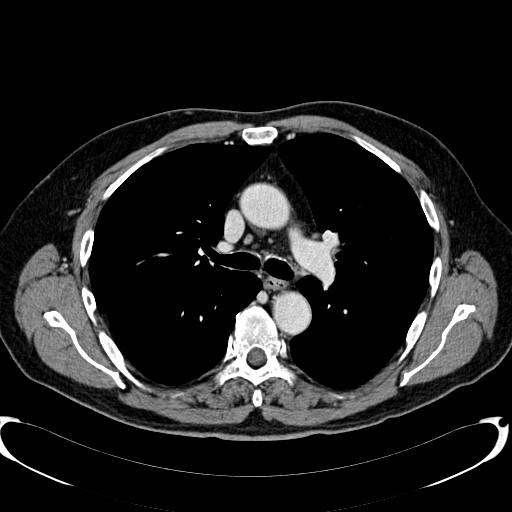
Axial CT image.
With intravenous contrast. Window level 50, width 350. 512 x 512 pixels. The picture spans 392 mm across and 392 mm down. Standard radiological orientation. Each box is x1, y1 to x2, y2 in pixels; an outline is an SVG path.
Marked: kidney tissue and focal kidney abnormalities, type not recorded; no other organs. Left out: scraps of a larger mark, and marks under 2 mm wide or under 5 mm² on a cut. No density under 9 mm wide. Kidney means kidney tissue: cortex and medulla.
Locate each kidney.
No kidney is on this slice, which lies about 17 cm above the level of the kidneys.
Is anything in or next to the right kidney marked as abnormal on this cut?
No.
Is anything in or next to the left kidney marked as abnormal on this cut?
No.